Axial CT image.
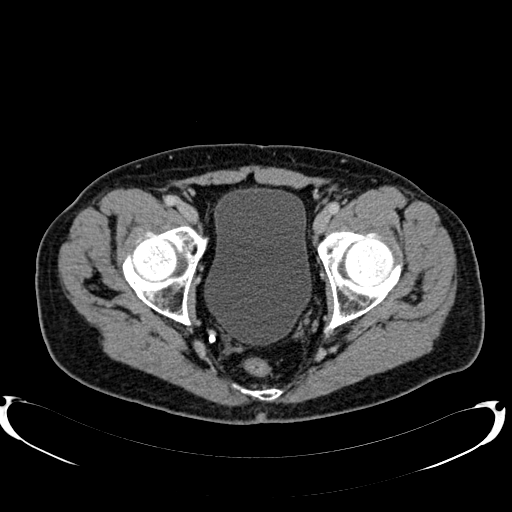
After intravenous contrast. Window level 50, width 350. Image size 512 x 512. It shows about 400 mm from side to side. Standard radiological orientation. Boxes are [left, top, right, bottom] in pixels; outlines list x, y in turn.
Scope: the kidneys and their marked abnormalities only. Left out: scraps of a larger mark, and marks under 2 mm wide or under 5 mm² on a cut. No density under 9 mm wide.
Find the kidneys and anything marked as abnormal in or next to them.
The slice lies below the level of the kidneys, by about 15 cm; no kidney tissue is cut.